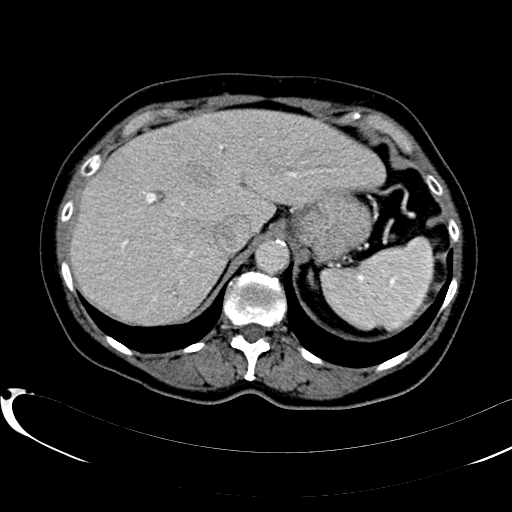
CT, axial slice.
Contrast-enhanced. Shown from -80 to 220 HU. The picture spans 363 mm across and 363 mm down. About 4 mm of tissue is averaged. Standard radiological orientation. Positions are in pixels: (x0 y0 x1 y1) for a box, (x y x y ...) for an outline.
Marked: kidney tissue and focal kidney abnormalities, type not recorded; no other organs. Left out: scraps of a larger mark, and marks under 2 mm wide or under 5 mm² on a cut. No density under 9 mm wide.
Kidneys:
This slice is less than 3 cm above the level of the kidneys and shows no kidney.